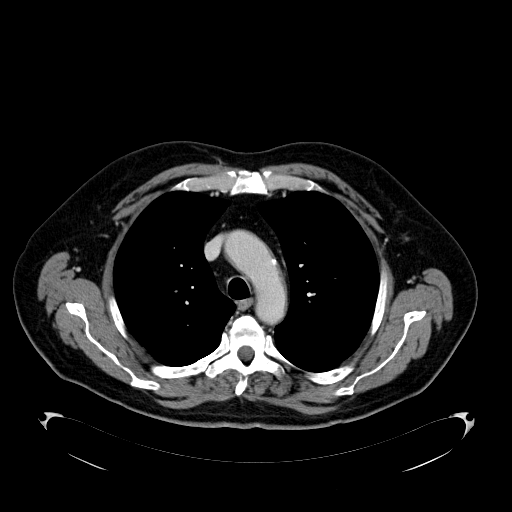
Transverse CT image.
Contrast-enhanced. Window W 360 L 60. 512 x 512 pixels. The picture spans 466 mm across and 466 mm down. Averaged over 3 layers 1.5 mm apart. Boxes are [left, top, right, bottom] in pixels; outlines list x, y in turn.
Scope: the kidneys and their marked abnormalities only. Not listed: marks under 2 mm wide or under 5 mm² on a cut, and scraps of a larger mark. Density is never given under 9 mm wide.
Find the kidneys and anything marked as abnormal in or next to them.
The slice lies above the level of the kidneys, by roughly 24 cm; no kidney tissue is cut.